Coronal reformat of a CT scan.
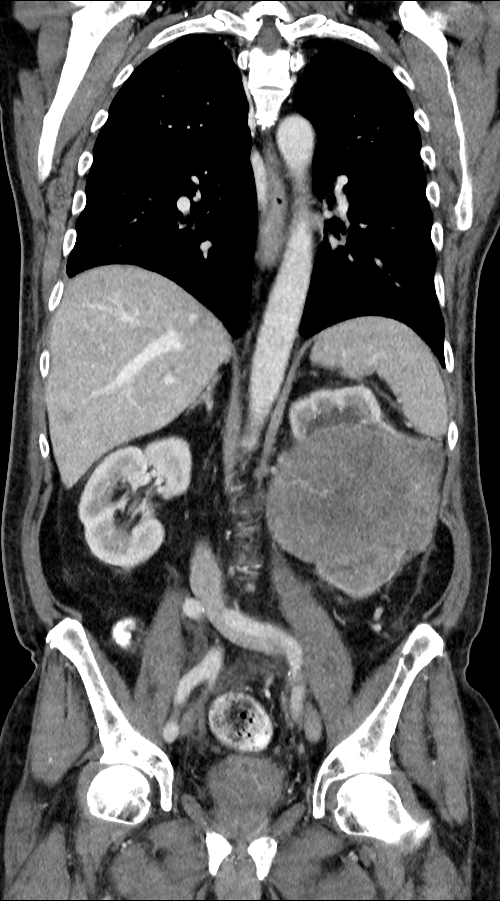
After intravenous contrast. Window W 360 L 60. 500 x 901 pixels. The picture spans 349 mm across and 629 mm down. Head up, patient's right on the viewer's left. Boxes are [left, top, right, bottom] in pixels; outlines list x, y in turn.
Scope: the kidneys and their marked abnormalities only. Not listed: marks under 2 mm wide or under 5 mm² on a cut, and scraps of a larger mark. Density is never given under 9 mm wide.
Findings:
The right renal parenchyma is at [77, 436, 194, 572]. Left kidney tissue: outline [350, 386, 367, 387, 378, 400, 380, 404, 381, 413, 386, 421, 397, 431, 382, 431, 375, 428, 369, 428, 363, 425, 338, 425, 325, 428, 319, 431, 315, 431, 307, 438, 300, 438, 298, 440, 295, 439, 291, 429, 290, 414, 294, 404, 299, 399, 318, 390, 338, 389, 341, 387].
The left kidney has a focal abnormality of 133 x 120 mm, outline [336, 425, 366, 425, 371, 428, 377, 428, 380, 430, 399, 432, 410, 437, 434, 442, 439, 445, 444, 450, 445, 453, 446, 464, 442, 471, 442, 480, 438, 483, 434, 537, 424, 549, 421, 549, 419, 551, 408, 552, 406, 554, 410, 558, 404, 558, 401, 560, 401, 569, 390, 577, 379, 589, 369, 595, 351, 596, 342, 592, 328, 581, 312, 564, 303, 562, 290, 554, 276, 540, 270, 531, 271, 518, 269, 516, 269, 512, 271, 509, 268, 507, 271, 503, 268, 498, 270, 496, 269, 490, 281, 469, 278, 465, 278, 461, 280, 459, 278, 456, 282, 452, 291, 450, 294, 447, 298, 438, 305, 438, 313, 431, 317, 431, 323, 428]; about 60 HU inside, higher than the kidney tissue beside it (about 35 HU).
No focal abnormality is marked in the right kidney on this image.